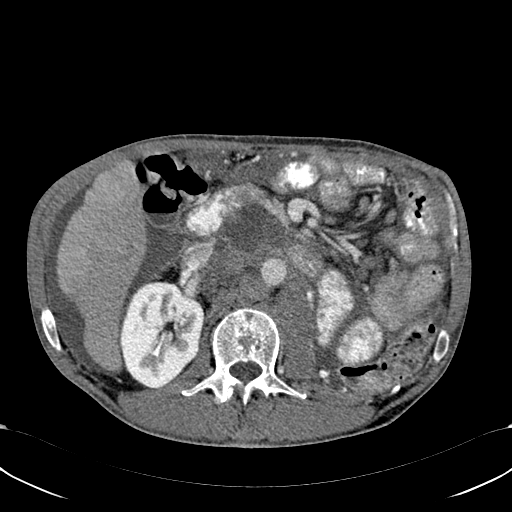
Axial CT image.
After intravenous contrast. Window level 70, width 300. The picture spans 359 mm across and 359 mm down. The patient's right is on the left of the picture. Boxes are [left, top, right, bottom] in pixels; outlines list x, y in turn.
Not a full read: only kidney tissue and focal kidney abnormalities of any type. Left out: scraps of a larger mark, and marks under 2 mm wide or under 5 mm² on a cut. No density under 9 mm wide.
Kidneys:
Right kidney tissue: outline [158, 282, 161, 282, 162, 284, 173, 284, 181, 291, 182, 294, 188, 295, 189, 297, 193, 298, 193, 300, 199, 304, 201, 309, 203, 309, 204, 323, 202, 324, 200, 341, 198, 342, 198, 351, 195, 357, 181, 370, 180, 374, 177, 377, 169, 381, 161, 388, 153, 388, 146, 387, 148, 385, 146, 384, 137, 381, 128, 372, 126, 359, 124, 358, 123, 354, 123, 348, 121, 347, 121, 331, 123, 330, 123, 324, 124, 319, 126, 318, 128, 305, 130, 304, 135, 292, 140, 290, 145, 285, 157, 284]. There is no left kidney.
No focal abnormality is marked in the right kidney on this image.